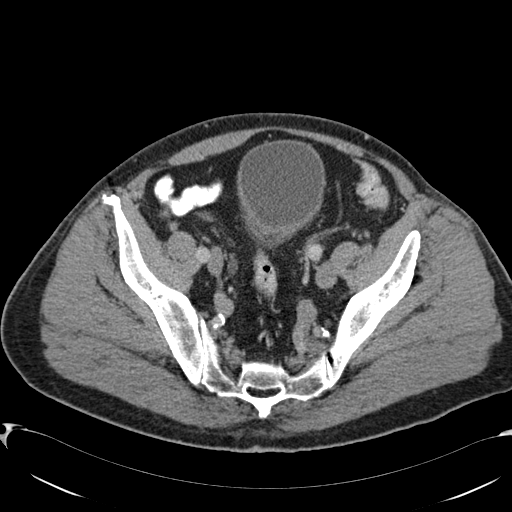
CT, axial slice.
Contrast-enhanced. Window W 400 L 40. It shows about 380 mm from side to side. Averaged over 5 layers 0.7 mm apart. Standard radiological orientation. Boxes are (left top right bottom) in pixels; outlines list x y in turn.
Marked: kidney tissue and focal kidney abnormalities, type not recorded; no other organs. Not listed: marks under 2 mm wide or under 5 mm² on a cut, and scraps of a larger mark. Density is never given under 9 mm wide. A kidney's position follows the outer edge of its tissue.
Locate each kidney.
No kidney is on this slice, which lies about 12 cm below the level of the kidney.
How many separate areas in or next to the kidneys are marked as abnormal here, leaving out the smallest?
None.